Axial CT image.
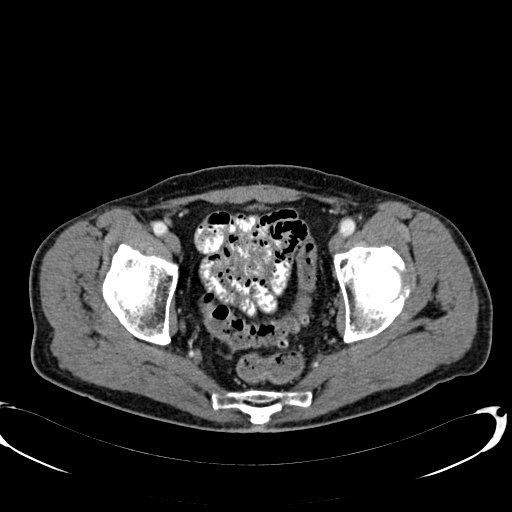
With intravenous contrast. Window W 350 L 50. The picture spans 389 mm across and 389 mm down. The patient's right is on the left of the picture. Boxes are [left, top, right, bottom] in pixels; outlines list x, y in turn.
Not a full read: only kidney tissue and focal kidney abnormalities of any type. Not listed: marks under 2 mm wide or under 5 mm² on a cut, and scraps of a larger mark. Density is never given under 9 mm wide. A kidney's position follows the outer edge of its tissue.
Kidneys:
This slice is roughly 15 cm below the level of the kidney and shows no kidney.